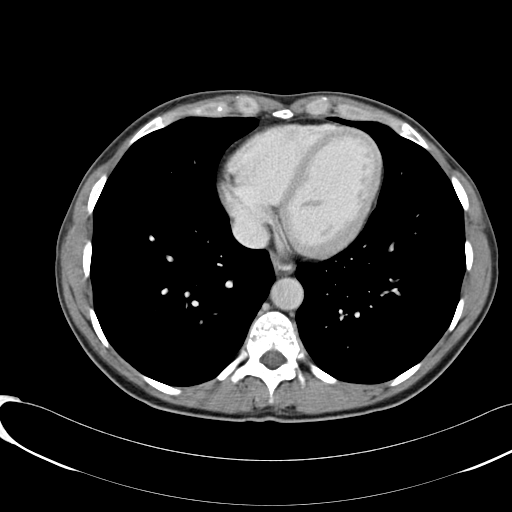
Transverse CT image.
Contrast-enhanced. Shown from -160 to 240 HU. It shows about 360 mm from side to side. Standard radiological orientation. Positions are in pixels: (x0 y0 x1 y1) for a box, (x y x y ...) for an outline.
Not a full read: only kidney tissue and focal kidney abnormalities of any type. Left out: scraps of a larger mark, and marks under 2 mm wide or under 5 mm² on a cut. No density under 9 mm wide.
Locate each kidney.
This slice is roughly 5 cm above the level of the kidneys and shows no kidney.
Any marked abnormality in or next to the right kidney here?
No.
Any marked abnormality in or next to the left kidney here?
No.